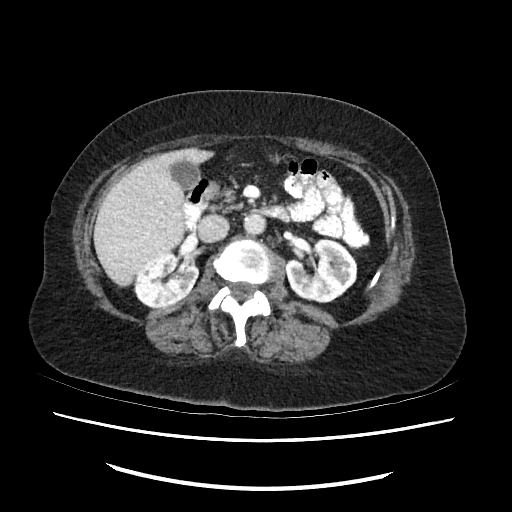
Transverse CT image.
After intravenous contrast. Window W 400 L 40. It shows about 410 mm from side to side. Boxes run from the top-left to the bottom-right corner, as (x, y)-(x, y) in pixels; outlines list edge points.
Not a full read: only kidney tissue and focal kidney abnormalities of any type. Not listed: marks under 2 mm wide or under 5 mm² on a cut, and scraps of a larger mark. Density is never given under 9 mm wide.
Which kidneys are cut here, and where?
The right renal parenchyma is at (133, 251)-(201, 310). The left renal parenchyma is at (284, 238)-(359, 304); the slice crosses its middle third.
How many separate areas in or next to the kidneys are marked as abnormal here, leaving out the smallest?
None.
No focal abnormality is marked in either kidney on this image.